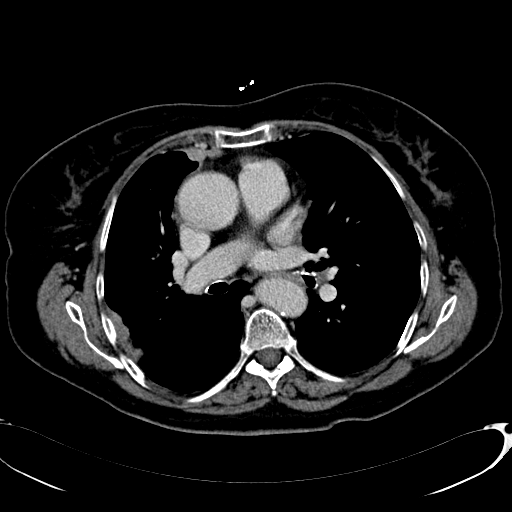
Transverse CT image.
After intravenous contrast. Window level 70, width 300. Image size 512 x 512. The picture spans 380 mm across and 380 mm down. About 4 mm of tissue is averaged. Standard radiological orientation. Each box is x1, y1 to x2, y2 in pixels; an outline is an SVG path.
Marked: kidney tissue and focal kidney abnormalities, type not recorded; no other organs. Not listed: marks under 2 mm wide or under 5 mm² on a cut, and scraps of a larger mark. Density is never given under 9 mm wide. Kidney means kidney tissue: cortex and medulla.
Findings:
The slice lies above the level of the kidneys, by about 14 cm; no kidney tissue is cut.